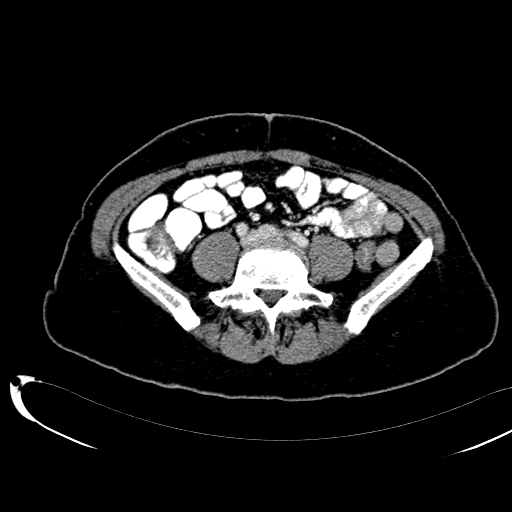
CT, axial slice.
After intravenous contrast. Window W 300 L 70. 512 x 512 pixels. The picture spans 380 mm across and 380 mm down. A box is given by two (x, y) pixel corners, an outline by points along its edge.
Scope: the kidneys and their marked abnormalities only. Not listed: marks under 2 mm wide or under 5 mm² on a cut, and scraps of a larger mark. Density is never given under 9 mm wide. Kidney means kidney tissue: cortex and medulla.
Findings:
The slice lies below the level of the kidneys, by about 3 cm; no kidney tissue is cut.